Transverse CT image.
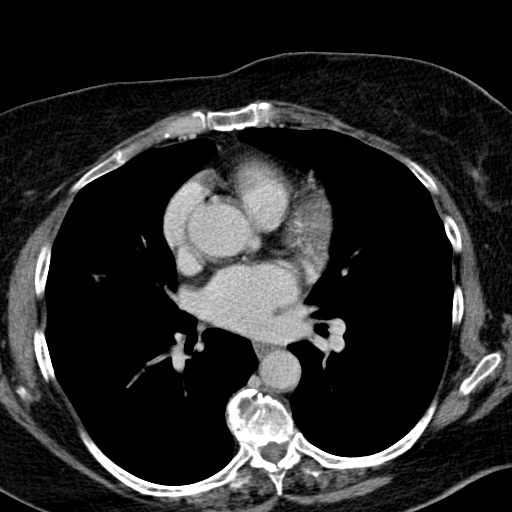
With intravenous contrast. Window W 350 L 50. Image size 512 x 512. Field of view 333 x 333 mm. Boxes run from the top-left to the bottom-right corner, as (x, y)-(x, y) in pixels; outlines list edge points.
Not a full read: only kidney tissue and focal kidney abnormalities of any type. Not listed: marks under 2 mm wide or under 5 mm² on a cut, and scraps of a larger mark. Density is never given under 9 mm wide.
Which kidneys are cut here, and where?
The slice lies above the level of the kidneys, by roughly 12 cm; no kidney tissue is cut.
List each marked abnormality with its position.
None.